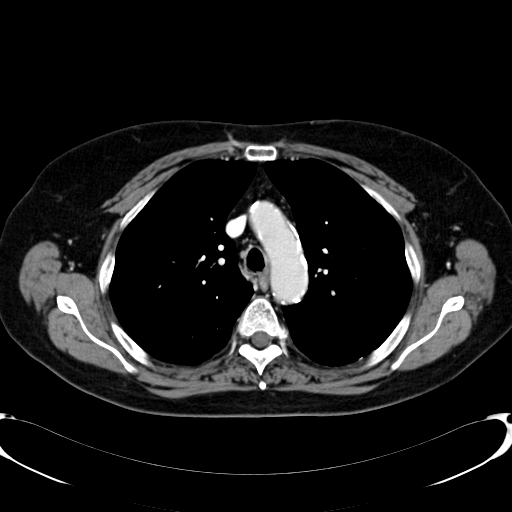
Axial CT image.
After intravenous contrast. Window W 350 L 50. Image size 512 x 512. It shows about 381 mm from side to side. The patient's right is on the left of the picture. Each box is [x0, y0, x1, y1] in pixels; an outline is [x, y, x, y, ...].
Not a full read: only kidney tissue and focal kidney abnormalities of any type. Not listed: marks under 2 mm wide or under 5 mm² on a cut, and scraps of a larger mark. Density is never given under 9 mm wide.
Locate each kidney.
This slice is roughly 18 cm above the level of the kidney and shows no kidney.
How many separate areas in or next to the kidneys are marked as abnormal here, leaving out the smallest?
None.